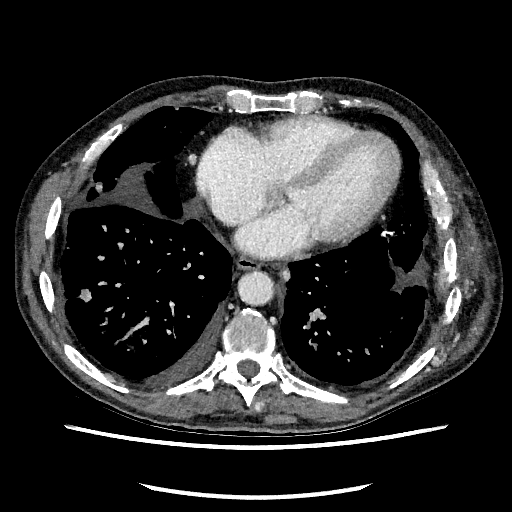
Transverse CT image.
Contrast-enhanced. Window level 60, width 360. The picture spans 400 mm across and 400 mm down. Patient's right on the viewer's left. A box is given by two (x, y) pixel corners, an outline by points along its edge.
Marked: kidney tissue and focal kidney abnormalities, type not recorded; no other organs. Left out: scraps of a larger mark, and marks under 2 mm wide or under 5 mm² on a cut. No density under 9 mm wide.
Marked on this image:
The slice lies above the level of the kidneys, by roughly 6 cm; no kidney tissue is cut.